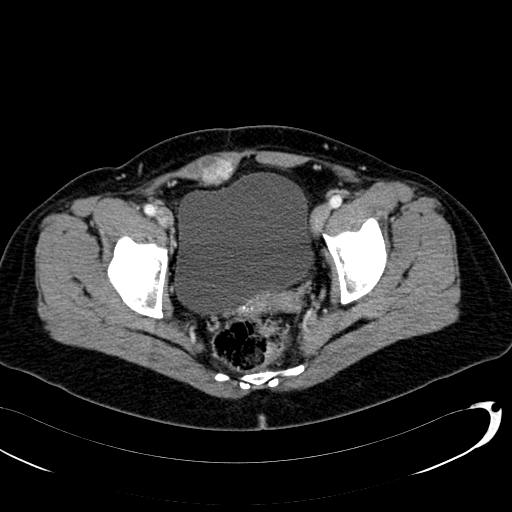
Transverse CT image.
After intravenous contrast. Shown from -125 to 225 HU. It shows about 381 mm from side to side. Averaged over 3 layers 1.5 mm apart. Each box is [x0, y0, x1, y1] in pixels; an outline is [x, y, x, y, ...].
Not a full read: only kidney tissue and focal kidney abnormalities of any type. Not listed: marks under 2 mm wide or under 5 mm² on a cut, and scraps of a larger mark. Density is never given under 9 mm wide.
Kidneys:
This slice is about 12 cm below the level of the kidneys and shows no kidney.